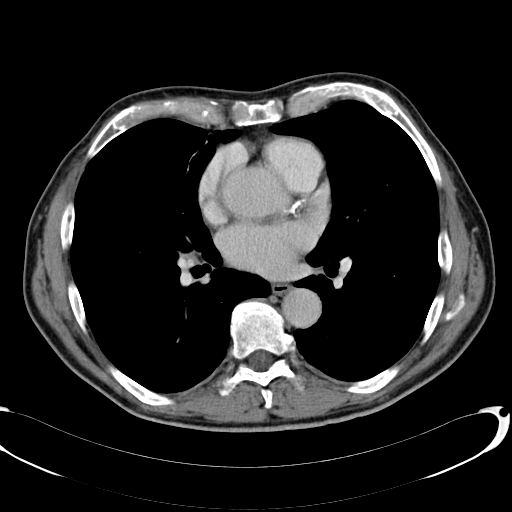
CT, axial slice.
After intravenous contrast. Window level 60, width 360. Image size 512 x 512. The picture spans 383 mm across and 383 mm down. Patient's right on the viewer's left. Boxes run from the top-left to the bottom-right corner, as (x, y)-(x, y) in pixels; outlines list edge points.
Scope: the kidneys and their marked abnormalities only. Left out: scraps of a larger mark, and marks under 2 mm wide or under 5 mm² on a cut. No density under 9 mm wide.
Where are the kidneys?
This slice is roughly 13 cm above the level of the kidneys and shows no kidney.
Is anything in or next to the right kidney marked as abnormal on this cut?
No.
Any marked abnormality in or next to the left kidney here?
No.